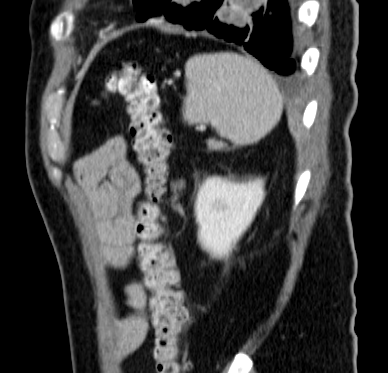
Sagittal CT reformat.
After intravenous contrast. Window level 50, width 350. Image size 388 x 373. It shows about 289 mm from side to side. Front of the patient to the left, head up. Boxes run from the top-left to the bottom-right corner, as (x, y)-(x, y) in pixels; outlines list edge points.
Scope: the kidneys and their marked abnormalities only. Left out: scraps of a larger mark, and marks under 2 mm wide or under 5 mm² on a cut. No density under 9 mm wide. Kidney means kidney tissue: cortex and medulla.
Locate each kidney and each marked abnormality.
Left kidney tissue: (193, 174)-(267, 261).
Focal abnormality of the left kidney, at (171, 179)-(185, 191); only its edge is cut here.